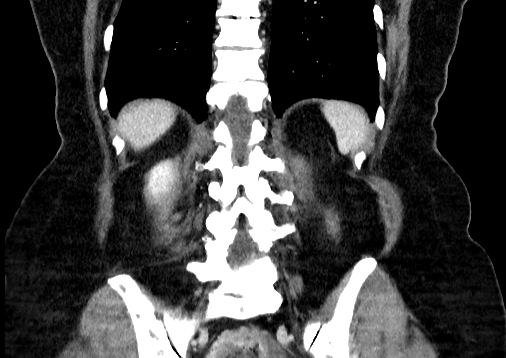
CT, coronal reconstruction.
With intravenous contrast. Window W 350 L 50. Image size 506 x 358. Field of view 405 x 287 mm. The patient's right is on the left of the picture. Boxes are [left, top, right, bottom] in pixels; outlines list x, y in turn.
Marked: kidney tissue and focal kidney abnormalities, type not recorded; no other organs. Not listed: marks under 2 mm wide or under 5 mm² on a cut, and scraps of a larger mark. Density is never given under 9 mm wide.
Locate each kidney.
The right renal parenchyma is at [144, 158, 177, 202]. No left kidney on this image.
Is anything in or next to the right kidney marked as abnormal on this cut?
None to list on this cut.
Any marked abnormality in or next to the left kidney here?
No.